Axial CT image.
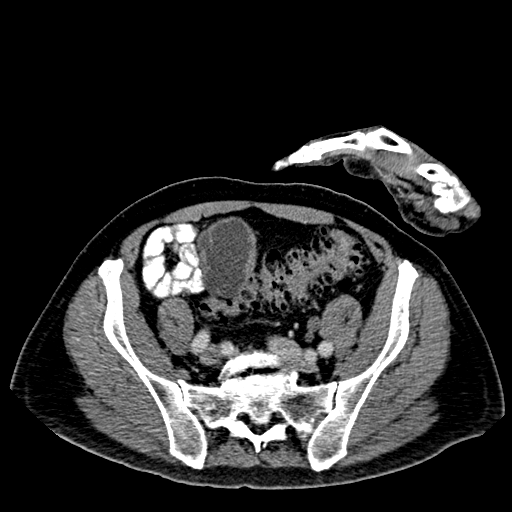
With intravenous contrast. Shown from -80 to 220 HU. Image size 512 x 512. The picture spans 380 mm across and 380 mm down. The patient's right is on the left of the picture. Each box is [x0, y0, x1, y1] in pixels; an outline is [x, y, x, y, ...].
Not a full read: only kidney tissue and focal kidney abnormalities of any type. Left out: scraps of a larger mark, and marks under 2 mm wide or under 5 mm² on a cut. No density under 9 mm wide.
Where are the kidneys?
No kidney is on this slice, which lies about 7 cm below the level of the kidney.
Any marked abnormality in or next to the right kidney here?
No.
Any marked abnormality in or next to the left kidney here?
No.